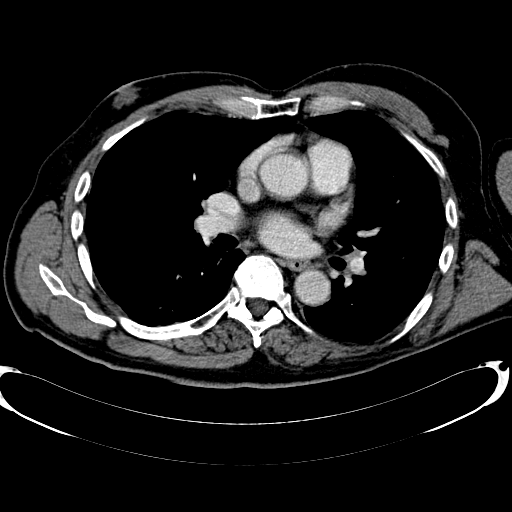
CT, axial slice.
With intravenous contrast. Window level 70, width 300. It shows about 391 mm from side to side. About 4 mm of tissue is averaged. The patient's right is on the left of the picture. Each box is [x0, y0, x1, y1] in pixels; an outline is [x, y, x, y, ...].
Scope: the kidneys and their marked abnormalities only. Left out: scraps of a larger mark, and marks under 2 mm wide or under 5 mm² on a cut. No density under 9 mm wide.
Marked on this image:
This slice is roughly 15 cm above the level of the kidneys and shows no kidney.